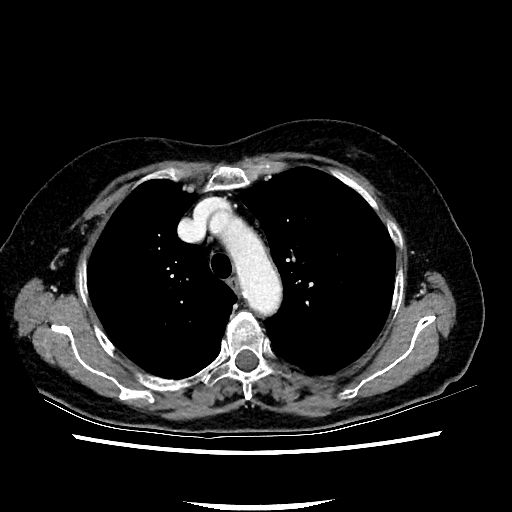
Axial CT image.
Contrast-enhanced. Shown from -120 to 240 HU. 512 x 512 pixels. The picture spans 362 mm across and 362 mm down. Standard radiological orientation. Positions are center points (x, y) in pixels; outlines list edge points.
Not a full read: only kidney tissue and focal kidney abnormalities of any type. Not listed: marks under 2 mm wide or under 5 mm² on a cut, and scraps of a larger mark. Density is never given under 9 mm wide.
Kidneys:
This slice is about 20 cm above the level of the kidneys and shows no kidney.